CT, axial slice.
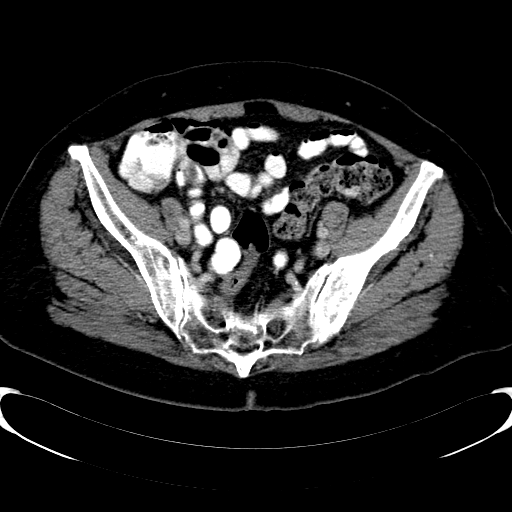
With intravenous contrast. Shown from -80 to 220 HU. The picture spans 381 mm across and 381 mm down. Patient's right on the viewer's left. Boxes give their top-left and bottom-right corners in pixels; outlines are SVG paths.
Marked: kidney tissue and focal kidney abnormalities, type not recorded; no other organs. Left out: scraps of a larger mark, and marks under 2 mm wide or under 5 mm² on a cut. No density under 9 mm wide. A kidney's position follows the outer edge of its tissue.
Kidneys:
No kidney is on this slice, which lies roughly 7 cm below the level of the kidneys.